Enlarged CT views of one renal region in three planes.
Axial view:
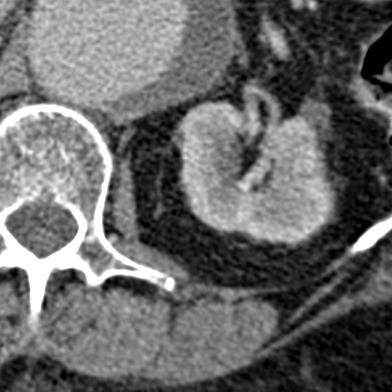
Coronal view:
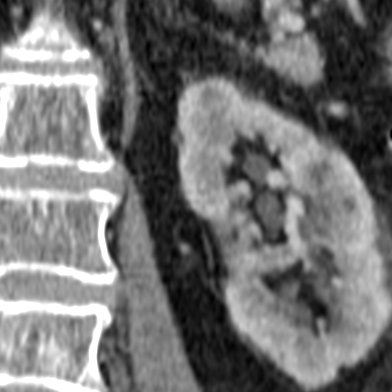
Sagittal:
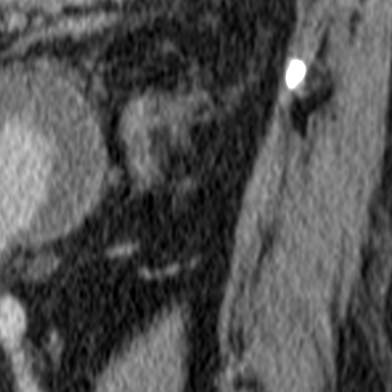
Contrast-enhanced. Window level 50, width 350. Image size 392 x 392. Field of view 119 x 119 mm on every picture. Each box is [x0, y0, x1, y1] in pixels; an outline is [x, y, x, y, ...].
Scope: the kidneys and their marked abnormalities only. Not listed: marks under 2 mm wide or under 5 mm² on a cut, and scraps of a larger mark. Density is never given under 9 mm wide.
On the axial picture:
Left kidney tissue: [177, 100, 338, 245], cut through its upper pole.
5 x 4 mm abnormality of the left kidney, anteromedial part, at [171, 128, 188, 148]. The left kidney has an abnormality of 9 x 7 mm, anterolateral part, at [301, 97, 334, 127].
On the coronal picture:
Left kidney tissue: outline [198, 76, 226, 77, 248, 95, 260, 97, 266, 105, 272, 106, 282, 115, 291, 116, 316, 135, 332, 145, 338, 146, 353, 162, 371, 196, 376, 224, 375, 247, 382, 265, 383, 281, 389, 305, 388, 322, 384, 333, 375, 344, 367, 359, 353, 367, 344, 369, 333, 382, 319, 391, 306, 391, 298, 383, 290, 381, 285, 373, 281, 372, 274, 363, 264, 357, 237, 332, 232, 323, 231, 316, 226, 311, 223, 291, 230, 272, 230, 245, 238, 240, 267, 255, 265, 267, 259, 272, 259, 276, 252, 283, 254, 300, 256, 302, 262, 302, 263, 294, 273, 294, 278, 302, 292, 305, 290, 315, 299, 319, 303, 327, 313, 328, 322, 323, 329, 322, 332, 318, 334, 306, 332, 279, 334, 270, 331, 257, 325, 248, 316, 242, 314, 233, 308, 224, 311, 212, 310, 207, 304, 204, 297, 194, 288, 189, 287, 183, 282, 178, 285, 173, 281, 167, 279, 158, 274, 148, 266, 144, 264, 136, 247, 136, 242, 140, 236, 147, 233, 163, 226, 173, 226, 182, 231, 187, 235, 199, 235, 221, 233, 225, 211, 225, 196, 212, 193, 206, 187, 203, 181, 183, 181, 150, 185, 137, 178, 126, 178, 109, 185, 85].
Abnormality of the left kidney, at [171, 129, 187, 148]; smaller than 5 mm in this plane.
Abnormality of the left kidney, upper pole, at [197, 84, 221, 99].
Left renal abnormality, at [251, 291, 266, 305]; under 5 mm on this cut.
8 x 6 mm abnormality of the left kidney, lateral part, at [307, 157, 333, 186].
Left renal abnormality, at [341, 198, 357, 211]; under 5 mm on this cut.
Abnormality of the left kidney, at [375, 227, 391, 256]; partly outside the picture.
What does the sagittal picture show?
Left kidney [123, 98, 158, 135].
The left kidney has an abnormality of 6 x 6 mm, at [127, 128, 148, 150].
The abnormality at [171, 128, 188, 148] (axial), [171, 129, 187, 148] (coronal) and [127, 128, 148, 150] (sagittal) is one and the same: left kidney, medial upper pole, transverse 4 mm, AP 5 mm, craniocaudal 5 mm.